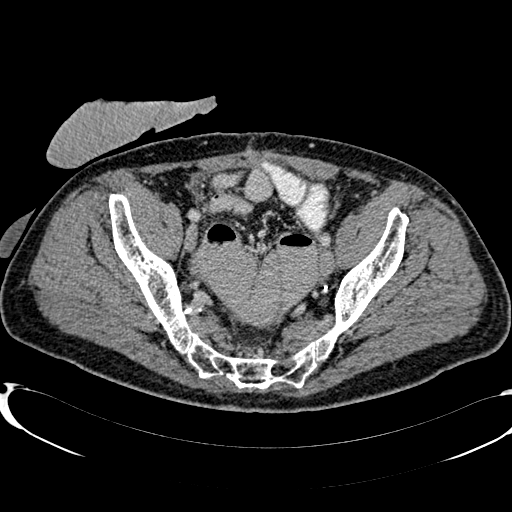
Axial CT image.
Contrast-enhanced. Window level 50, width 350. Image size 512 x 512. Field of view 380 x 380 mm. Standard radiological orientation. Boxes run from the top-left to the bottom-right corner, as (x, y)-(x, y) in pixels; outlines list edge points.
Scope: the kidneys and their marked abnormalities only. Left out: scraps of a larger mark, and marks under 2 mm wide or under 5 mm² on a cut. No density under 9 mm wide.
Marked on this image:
No kidney is on this slice, which lies about 9 cm below the level of the kidney.